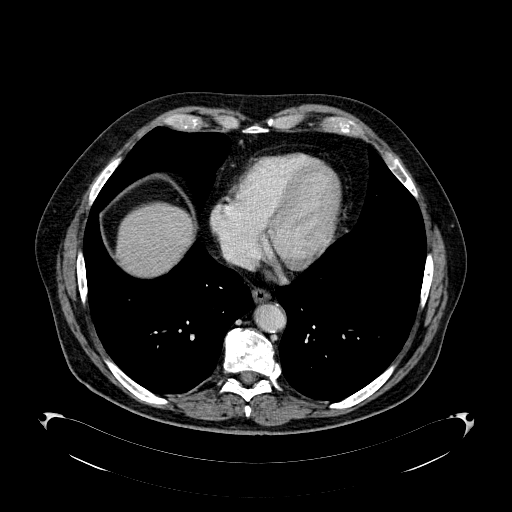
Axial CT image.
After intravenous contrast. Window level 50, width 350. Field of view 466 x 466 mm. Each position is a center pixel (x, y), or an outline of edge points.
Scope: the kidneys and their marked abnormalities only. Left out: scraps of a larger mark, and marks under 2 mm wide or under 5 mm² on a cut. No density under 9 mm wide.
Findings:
The slice lies above the level of the kidneys, by about 11 cm; no kidney tissue is cut.